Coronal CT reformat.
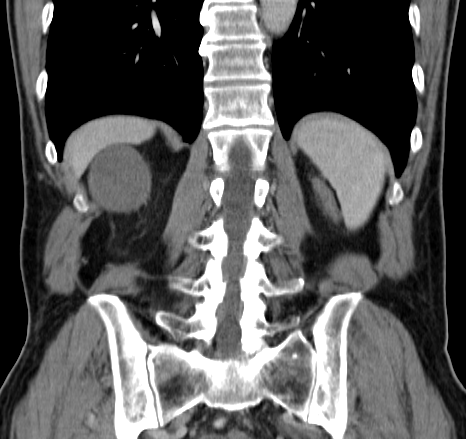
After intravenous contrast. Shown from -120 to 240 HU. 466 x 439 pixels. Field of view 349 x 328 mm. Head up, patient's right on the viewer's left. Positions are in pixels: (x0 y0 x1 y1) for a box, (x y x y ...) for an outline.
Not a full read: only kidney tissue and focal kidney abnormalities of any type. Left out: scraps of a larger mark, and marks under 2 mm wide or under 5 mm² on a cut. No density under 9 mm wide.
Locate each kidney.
On the right, this cut meets only the focal abnormality; it joins the kidney tissue on other slices. No left kidney on this image.
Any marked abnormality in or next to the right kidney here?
Yes. 52 mm focal abnormality of the right kidney, outline (116 142 127 142 131 144 132 147 141 156 148 168 149 173 149 183 145 198 137 206 126 211 114 211 105 209 93 198 89 189 89 174 91 169 89 162 101 149); about 35 HU inside.
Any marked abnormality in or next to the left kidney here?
No.